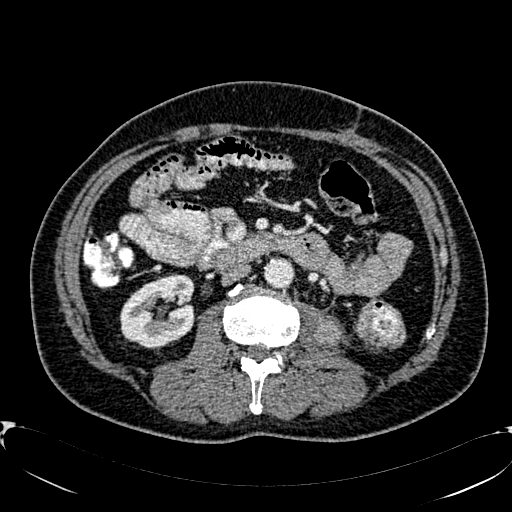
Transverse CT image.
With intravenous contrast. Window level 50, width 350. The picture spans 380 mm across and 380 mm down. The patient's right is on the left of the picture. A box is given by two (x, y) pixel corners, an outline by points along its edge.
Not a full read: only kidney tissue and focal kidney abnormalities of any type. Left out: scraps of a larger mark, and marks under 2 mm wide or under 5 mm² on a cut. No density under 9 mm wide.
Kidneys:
Right kidney tissue: (119, 273)-(196, 349). The left renal fossa holds no kidney.
The right kidney shows no marked lesion here.